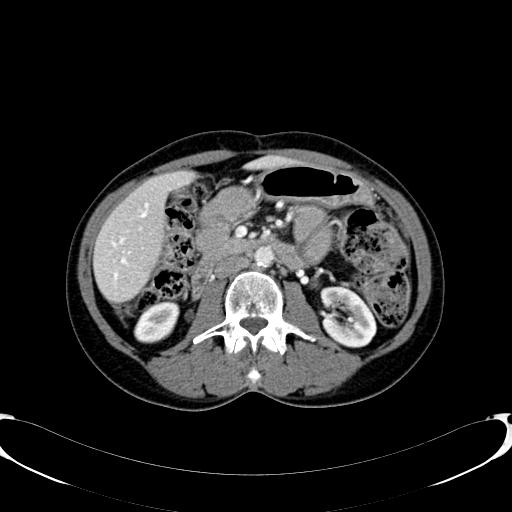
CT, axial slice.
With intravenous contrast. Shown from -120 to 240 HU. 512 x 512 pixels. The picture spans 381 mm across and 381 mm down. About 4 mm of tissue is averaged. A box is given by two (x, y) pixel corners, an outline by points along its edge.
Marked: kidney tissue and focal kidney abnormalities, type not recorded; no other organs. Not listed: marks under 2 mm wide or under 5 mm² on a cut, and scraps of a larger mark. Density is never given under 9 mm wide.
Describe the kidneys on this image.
Right kidney tissue: outline (161, 302) (175, 302) (179, 306) (179, 316) (177, 317) (176, 324) (172, 332) (164, 339) (154, 341) (153, 343) (144, 343) (143, 341) (138, 340) (136, 336) (136, 327) (142, 313) (151, 306) (160, 304), at the level of its lower pole. Left kidney tissue: outline (333, 286) (341, 286) (342, 288) (347, 288) (351, 290) (357, 296) (359, 296) (371, 310) (372, 315) (374, 316) (377, 324) (377, 331) (370, 343) (365, 345) (364, 347) (347, 347) (346, 345) (340, 344) (338, 341) (332, 339) (325, 331) (323, 325) (324, 318) (336, 318) (341, 324) (350, 324) (353, 321) (351, 313) (342, 304) (332, 304) (331, 304) (334, 306) (325, 306) (323, 299) (321, 298) (321, 293) (327, 287).
No abnormality is recorded in either kidney on this cut.